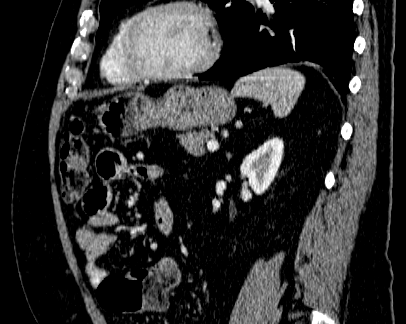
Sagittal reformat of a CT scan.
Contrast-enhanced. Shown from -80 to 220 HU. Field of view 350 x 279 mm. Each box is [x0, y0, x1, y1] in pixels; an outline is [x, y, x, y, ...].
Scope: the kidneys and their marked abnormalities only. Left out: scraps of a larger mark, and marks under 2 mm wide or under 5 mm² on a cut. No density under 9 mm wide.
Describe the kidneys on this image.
The left renal parenchyma is at [238, 136, 285, 195].
No lesion is recorded in the left kidney on this cut.